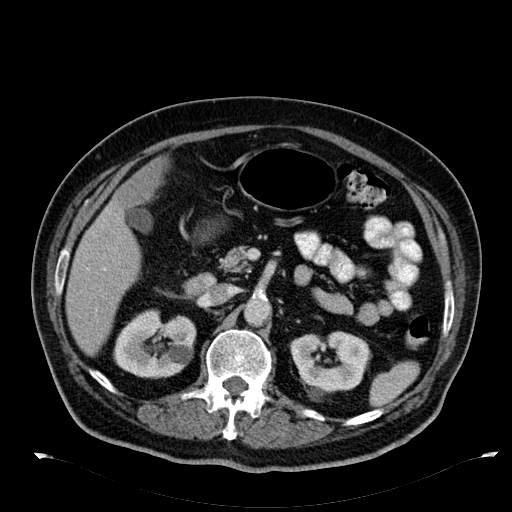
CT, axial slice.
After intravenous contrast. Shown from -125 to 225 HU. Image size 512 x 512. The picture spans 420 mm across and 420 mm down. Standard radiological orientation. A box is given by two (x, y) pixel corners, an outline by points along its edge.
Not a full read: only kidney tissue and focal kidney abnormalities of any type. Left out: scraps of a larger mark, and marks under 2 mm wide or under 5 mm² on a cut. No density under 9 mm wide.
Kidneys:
Right kidney tissue: outline (146, 312) (156, 312) (159, 316) (158, 320) (165, 325) (175, 318) (186, 318) (194, 325) (195, 328) (195, 340) (193, 346) (186, 344) (174, 344) (171, 337) (167, 335) (166, 332) (160, 333) (156, 337) (151, 338) (144, 344) (144, 350) (148, 354) (152, 356) (157, 356) (159, 358) (167, 355) (169, 359) (174, 363) (184, 365) (180, 372) (167, 378) (138, 377) (134, 373) (128, 372) (121, 367) (116, 359) (116, 345) (118, 335) (130, 322). Left kidney tissue: outline (334, 332) (343, 332) (354, 335) (357, 338) (363, 340) (367, 344) (369, 357) (366, 369) (363, 373) (361, 383) (351, 390) (326, 391) (318, 386) (309, 387) (301, 378) (299, 370) (297, 369) (294, 362) (293, 356) (291, 355) (290, 345) (295, 339) (300, 338) (301, 336) (308, 334) (317, 335) (321, 339) (321, 343) (319, 344) (317, 350) (313, 352) (311, 355) (315, 358) (316, 365) (326, 369) (335, 368) (341, 365) (341, 362) (338, 356) (336, 355) (335, 351) (328, 345) (327, 339) (328, 336).
Lesion of the right kidney, medial part, 22 mm, at (166, 343)-(195, 366); average density 10 HU, near water density, lower than the kidney tissue beside it (about 95 HU). The left kidney has a lesion of 17 mm, posterior part, at (305, 385)-(328, 404); average density 5 HU, hypodense to the adjacent parenchyma (130 HU).